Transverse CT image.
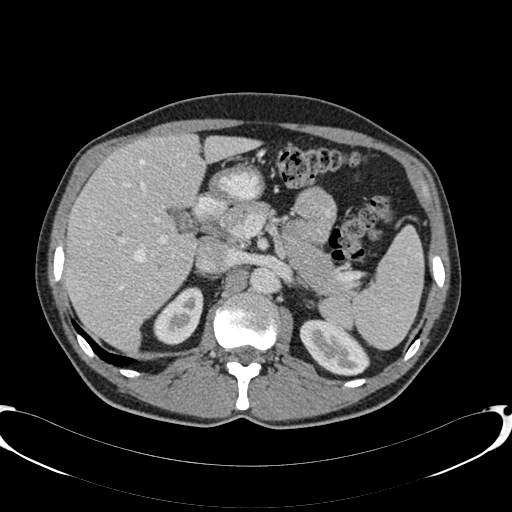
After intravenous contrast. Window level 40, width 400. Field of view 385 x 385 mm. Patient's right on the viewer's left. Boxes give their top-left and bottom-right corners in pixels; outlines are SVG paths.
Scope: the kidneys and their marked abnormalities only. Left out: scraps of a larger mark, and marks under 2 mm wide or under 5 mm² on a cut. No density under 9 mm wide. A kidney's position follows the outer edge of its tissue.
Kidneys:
Right kidney x1=153 y1=286 x2=205 y2=347, at the level of its upper pole. The left renal parenchyma is at x1=298 y1=318 x2=371 y2=378, cut through its upper pole.
No focal abnormality is marked in either kidney on this image.